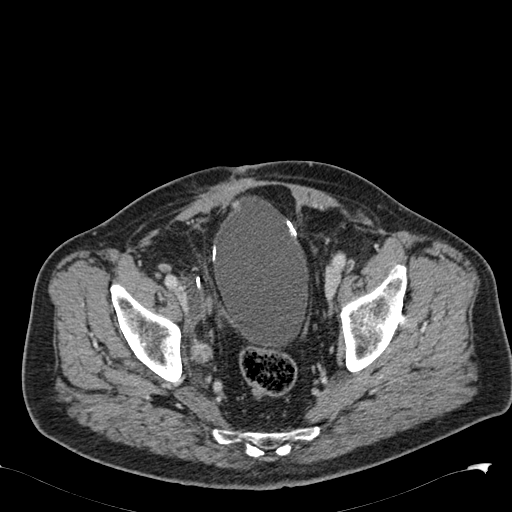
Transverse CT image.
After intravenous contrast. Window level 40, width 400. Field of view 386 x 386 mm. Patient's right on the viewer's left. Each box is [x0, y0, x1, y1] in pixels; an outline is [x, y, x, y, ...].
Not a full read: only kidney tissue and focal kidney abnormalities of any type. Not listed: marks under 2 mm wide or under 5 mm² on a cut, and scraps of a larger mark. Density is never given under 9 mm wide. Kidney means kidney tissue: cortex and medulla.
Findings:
The slice lies below the level of the kidney, by roughly 10 cm; no kidney tissue is cut.